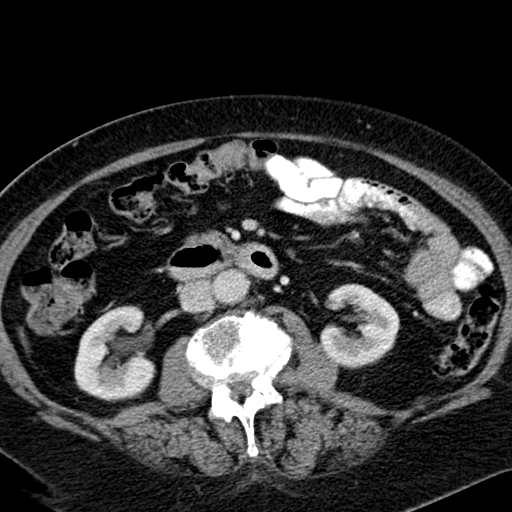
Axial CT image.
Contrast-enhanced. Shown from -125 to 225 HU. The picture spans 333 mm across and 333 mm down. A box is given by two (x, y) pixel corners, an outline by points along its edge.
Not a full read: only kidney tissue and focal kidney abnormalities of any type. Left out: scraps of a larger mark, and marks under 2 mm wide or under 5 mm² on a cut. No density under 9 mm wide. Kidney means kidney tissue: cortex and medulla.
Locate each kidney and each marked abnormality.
The right renal parenchyma is at (72, 304)-(156, 402), at the level of its middle third. Left kidney tissue: (319, 282)-(401, 369).
No focal abnormality is marked in either kidney on this image.